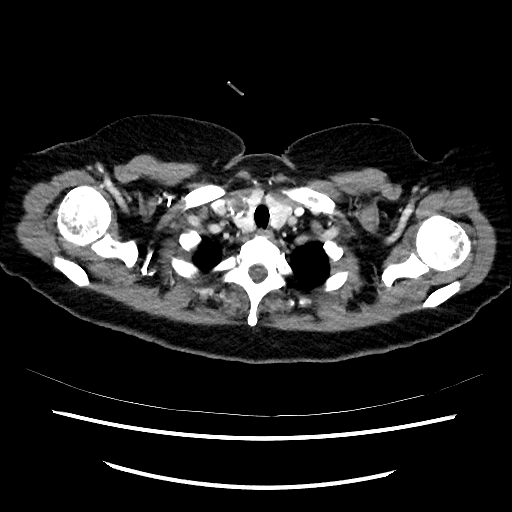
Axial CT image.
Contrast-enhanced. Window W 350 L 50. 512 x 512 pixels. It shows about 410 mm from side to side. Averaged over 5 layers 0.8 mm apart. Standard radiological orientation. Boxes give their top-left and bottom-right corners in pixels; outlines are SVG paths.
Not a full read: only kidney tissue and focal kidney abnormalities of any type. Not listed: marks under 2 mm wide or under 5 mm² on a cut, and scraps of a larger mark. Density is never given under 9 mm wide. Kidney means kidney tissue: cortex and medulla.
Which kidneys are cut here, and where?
This slice is about 24 cm above the level of the kidneys and shows no kidney.
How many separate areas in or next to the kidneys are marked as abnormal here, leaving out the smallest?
None.